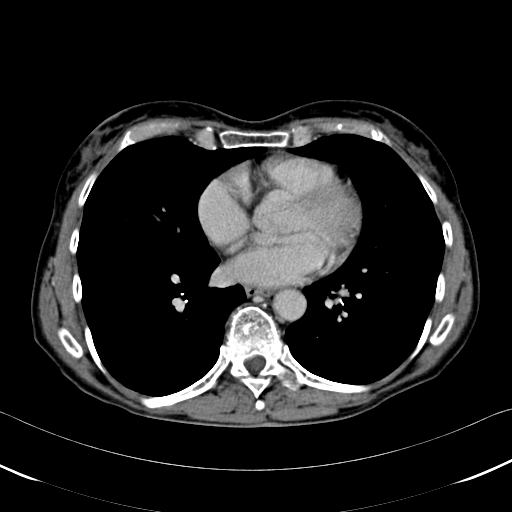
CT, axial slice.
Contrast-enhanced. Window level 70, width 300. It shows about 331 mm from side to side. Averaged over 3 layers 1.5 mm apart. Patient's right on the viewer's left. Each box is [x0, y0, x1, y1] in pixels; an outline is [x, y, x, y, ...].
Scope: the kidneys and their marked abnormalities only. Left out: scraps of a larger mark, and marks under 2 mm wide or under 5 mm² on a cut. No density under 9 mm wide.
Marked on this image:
This slice is roughly 10 cm above the level of the kidneys and shows no kidney.